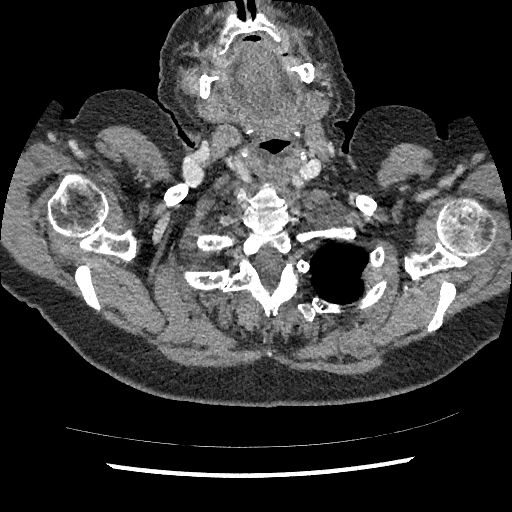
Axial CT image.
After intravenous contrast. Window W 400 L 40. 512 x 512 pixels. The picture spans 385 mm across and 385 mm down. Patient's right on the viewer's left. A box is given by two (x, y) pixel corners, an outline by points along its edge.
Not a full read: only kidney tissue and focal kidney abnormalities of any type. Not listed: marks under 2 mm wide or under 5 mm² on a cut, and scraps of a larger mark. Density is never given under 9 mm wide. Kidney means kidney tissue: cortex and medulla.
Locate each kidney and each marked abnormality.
The slice lies above the level of the kidneys, by roughly 20 cm; no kidney tissue is cut.